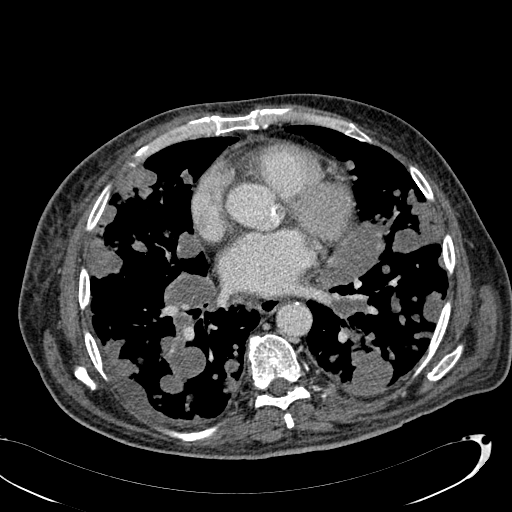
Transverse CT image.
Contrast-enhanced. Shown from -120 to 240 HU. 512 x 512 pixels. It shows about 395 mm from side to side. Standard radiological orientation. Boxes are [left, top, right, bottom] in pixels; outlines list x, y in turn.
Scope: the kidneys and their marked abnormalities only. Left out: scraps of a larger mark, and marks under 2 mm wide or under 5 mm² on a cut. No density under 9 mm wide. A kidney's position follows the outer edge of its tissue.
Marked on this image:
The slice lies above the level of the kidneys, by about 10 cm; no kidney tissue is cut.